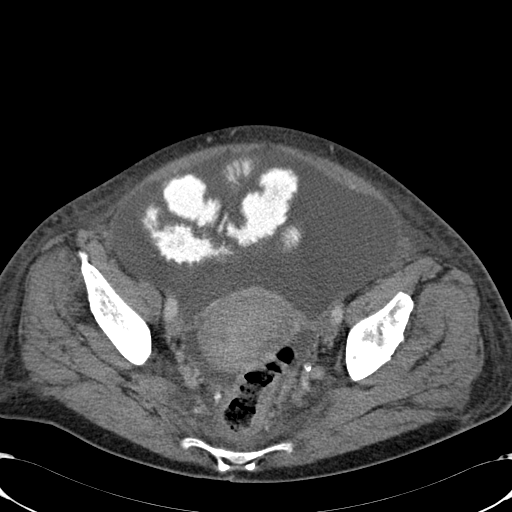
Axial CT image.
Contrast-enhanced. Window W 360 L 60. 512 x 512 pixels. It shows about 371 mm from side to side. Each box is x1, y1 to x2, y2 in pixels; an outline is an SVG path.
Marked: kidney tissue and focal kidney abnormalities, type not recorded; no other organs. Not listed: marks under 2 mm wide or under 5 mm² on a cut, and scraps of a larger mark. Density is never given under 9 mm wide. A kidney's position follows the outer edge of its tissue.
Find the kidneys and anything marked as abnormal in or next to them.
This slice is roughly 11 cm below the level of the kidneys and shows no kidney.